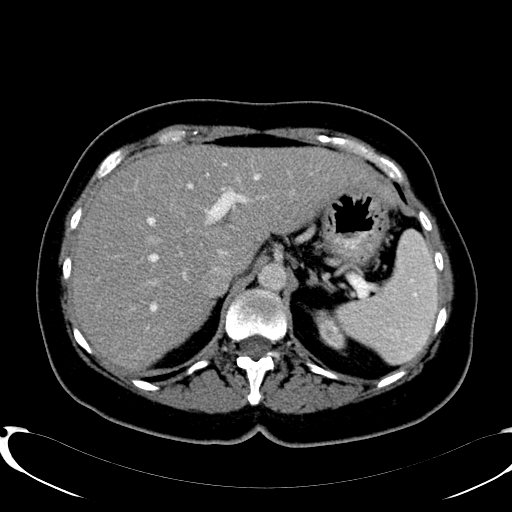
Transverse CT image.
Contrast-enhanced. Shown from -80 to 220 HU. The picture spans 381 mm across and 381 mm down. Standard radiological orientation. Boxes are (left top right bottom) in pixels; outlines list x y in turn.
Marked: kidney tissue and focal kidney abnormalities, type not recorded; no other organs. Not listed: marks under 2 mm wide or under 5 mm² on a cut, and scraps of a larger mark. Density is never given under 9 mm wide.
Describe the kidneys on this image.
The right kidney is not seen on this cut. Left kidney tissue: outline (321 310 324 310 325 312 328 312 331 314 331 316 335 320 337 326 339 327 340 331 343 333 344 336 344 347 343 348 340 349 333 348 330 345 325 343 321 339 320 332 318 331 318 326 316 321 317 313 320 312), cut through its upper pole.
No focal abnormality is marked in the left kidney on this image.